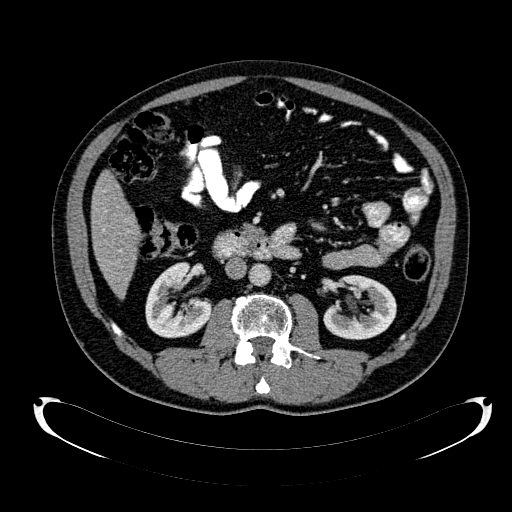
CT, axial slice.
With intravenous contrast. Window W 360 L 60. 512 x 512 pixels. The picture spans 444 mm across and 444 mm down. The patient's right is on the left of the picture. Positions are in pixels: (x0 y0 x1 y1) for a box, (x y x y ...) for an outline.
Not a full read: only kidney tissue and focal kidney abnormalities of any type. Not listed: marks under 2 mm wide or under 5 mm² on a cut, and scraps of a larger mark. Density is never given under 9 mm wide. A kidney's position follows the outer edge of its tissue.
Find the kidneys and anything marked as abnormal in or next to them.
Right kidney tissue: outline (182 262 188 263 191 269 189 272 187 272 182 284 180 286 175 286 170 290 170 295 168 297 167 302 173 304 175 312 183 316 184 316 191 309 194 300 209 302 211 304 211 315 208 321 202 327 188 336 159 336 152 331 148 326 145 315 147 299 152 286 157 278 169 267), at the level of its interpolar region. Left kidney tissue: outline (346 276 365 276 380 283 392 293 396 301 396 314 390 326 382 333 370 338 346 339 333 334 326 328 324 323 324 315 330 307 337 308 337 313 341 316 347 318 353 317 356 320 358 320 361 316 366 316 375 306 371 302 371 295 367 293 365 290 359 289 356 286 351 285 349 283 345 283 345 281 341 280), cut through its interpolar region.
No focal abnormality is marked in either kidney on this image.